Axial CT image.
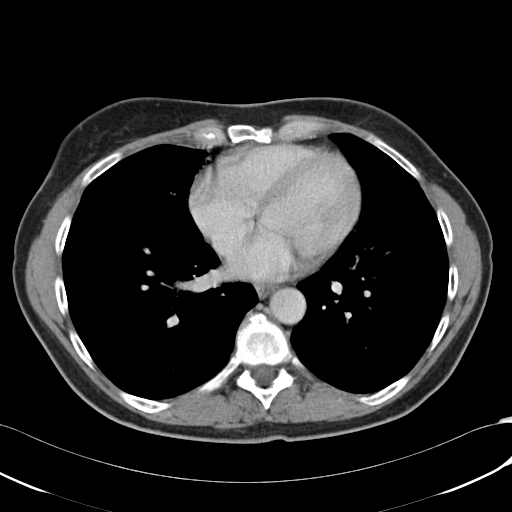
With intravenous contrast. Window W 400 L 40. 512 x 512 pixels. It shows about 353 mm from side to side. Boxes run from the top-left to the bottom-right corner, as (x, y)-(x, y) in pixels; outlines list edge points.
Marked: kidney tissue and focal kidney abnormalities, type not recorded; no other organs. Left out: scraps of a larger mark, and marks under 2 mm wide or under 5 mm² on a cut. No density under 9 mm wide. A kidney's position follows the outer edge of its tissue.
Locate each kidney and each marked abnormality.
This slice is about 9 cm above the level of the kidneys and shows no kidney.